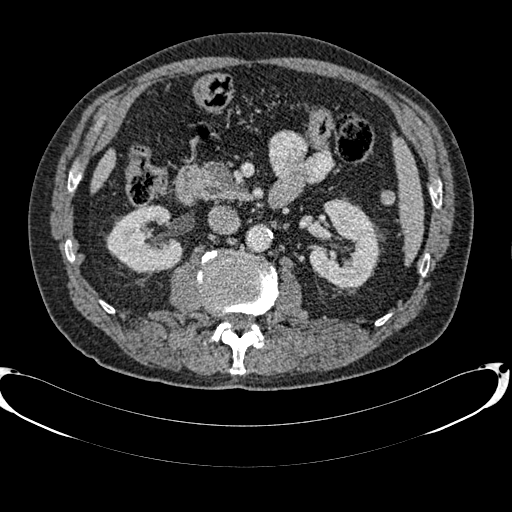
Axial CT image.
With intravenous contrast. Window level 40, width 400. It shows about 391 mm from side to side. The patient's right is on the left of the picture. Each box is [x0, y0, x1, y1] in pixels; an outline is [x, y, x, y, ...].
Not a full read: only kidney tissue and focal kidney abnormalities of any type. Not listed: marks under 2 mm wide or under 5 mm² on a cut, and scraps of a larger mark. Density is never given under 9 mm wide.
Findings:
The right renal parenchyma is at [105, 204, 184, 274]. Left kidney tissue: [308, 198, 380, 290].
No abnormality is recorded in either kidney on this cut.